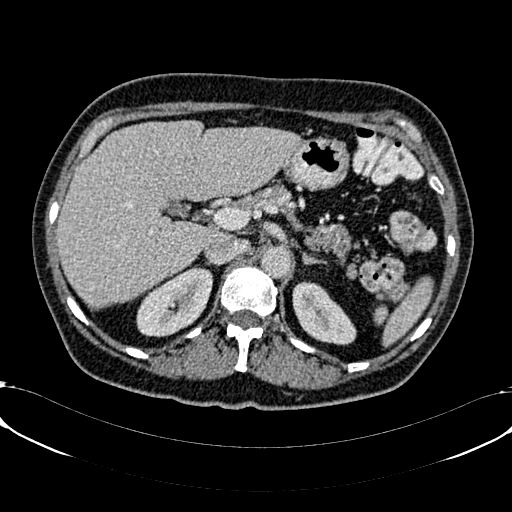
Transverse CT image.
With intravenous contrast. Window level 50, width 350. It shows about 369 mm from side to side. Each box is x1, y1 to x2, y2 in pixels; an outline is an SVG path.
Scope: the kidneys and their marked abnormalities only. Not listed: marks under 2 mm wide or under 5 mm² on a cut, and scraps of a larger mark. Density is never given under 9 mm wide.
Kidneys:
Right kidney tissue: x1=135 y1=266 x2=215 y2=339, at the level of its upper third. The left renal parenchyma is at x1=291 y1=280 x2=359 y2=346, cut through its upper third.
No focal abnormality is marked in either kidney on this image.